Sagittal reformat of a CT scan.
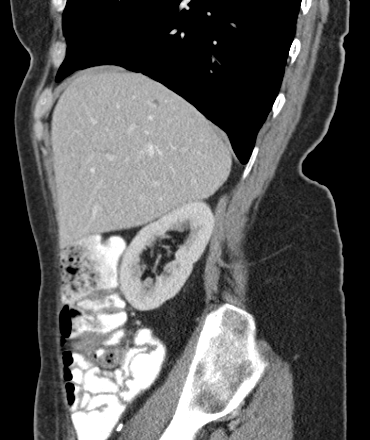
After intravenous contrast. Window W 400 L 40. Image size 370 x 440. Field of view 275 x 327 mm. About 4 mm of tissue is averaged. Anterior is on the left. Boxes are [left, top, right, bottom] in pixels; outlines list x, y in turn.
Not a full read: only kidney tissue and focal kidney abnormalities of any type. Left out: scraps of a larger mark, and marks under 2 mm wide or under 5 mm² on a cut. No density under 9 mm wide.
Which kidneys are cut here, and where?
Right kidney tissue: [118, 200, 216, 312].
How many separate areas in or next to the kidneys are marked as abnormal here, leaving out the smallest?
None.
No focal abnormality is marked in the right kidney on this image.